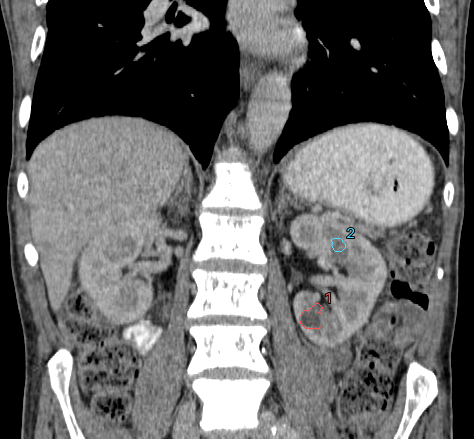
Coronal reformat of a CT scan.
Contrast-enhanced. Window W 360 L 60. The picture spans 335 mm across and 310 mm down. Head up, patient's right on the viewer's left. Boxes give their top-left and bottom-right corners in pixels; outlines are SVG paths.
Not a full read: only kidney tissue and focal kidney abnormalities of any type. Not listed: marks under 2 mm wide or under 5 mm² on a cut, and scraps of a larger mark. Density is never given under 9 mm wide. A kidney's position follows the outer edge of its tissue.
Right kidney tissue: outline M142 216H157L163 219L164 222L155 233H152L144 241V246L140 254L129 265L119 269L120 273L123 276L125 274H135L136 278L152 287L154 291L149 307L143 316L138 320L127 325H117L112 322H109L104 313L98 311V307L95 305L94 300L82 288L80 284L81 253L88 245L89 238H91L95 233H102L104 228L108 225L112 223H120L122 221H127L129 219H137Z. Left kidney tissue: outline M302 214H311L313 216H318L323 219L336 221L338 223H342L354 229L368 240L380 252L386 263V282L380 290L377 299L373 304L372 310L369 313L366 320L355 333L334 348H327L325 346L315 344L303 333L302 328L299 325L294 314L293 301L297 293L300 291L319 293V304L310 312H305L301 318L303 325L307 327H318L320 325V316L317 313V310L326 308L330 312L333 309L329 305V302L339 301L341 298V294L338 291L337 283L333 276H345L348 273L338 263H337L333 269H326L322 267L319 265L318 259H315L310 256L308 250L296 246L292 239L293 237L290 232V227L293 221Z.
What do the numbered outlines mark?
1. Abnormality of the left kidney, medial lower third, 18 mm, about 15 HU inside, near water density.
2. The left kidney has an abnormality of 9 mm.